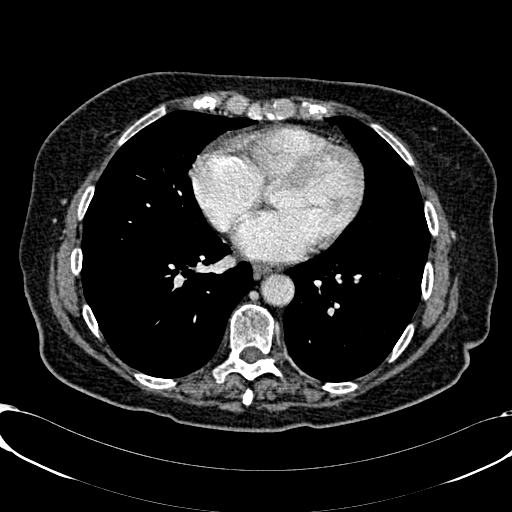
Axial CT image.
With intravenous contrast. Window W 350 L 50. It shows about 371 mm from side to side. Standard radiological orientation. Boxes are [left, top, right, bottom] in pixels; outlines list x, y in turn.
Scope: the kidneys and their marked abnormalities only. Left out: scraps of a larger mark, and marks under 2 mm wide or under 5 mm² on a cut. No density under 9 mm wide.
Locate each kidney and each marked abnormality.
No kidney is on this slice, which lies about 7 cm above the level of the kidneys.